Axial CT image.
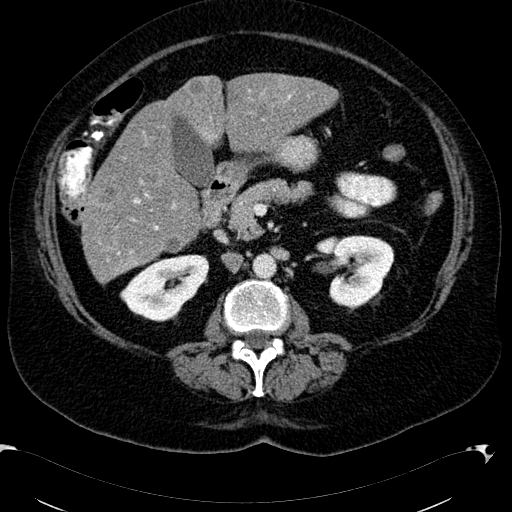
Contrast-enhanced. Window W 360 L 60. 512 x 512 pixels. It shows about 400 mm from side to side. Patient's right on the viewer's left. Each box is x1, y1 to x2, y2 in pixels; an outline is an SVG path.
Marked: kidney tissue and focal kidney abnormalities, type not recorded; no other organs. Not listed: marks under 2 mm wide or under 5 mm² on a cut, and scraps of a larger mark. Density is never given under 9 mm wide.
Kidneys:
Right kidney tissue: outline M188 255H199L204 257L208 262L209 270L204 283H202L200 287L197 289L195 296L189 298L187 301L183 303L177 315L172 319L154 320L148 319L147 317L140 314H136L129 308L127 302L123 299V291L137 275H139L142 271L149 268L156 262L167 260L169 258Z. Left kidney tissue: outline M347 237L378 238L381 241L388 243L394 252V260L392 266L388 274L385 276L380 291L369 301L356 307L342 305L341 303L335 301L330 296V285L337 276H343L346 280L349 276L353 274V270L361 264L360 263L354 257H347L345 255L337 256L335 255L333 250L331 253H323L318 248L319 243L325 241L326 239L334 238L339 241L340 239Z, at the level of its interpolar region.
No focal abnormality is marked in either kidney on this image.